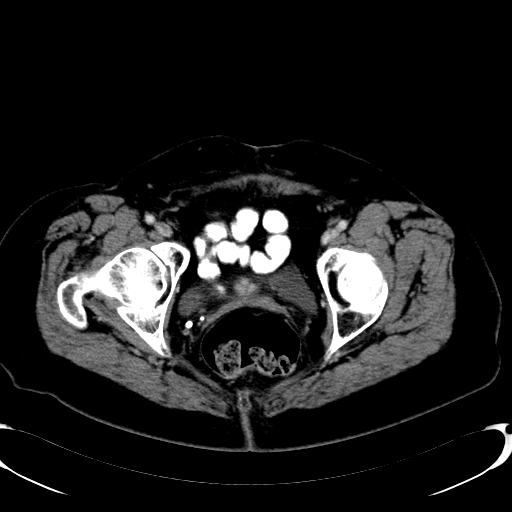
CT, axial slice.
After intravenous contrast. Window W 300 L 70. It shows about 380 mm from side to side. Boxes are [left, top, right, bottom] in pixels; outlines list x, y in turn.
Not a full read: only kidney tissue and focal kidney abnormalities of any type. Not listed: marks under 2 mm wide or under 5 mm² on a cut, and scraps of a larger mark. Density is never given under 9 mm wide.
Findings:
The slice lies below the level of the kidneys, by about 15 cm; no kidney tissue is cut.